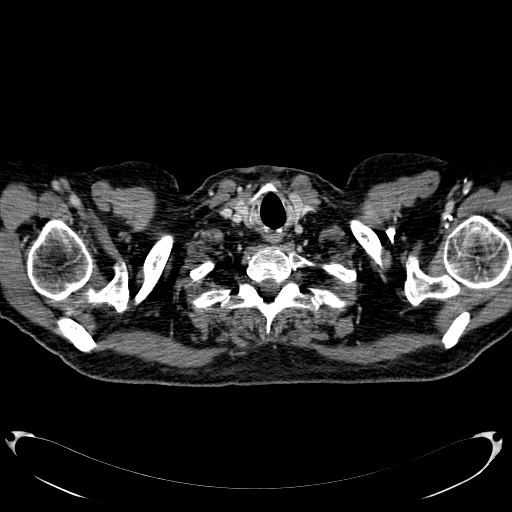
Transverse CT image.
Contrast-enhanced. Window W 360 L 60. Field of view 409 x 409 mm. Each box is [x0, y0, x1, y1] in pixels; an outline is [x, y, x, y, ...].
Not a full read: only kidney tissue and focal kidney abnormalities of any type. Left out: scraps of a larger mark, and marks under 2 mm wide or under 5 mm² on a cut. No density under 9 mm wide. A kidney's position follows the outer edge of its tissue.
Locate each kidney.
The slice lies above the level of the kidneys, by about 25 cm; no kidney tissue is cut.
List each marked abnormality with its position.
None.